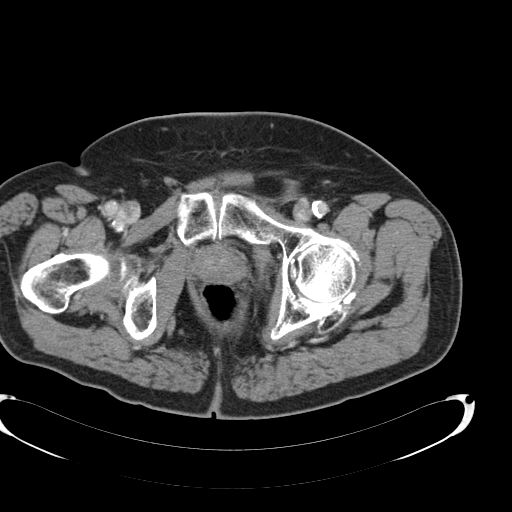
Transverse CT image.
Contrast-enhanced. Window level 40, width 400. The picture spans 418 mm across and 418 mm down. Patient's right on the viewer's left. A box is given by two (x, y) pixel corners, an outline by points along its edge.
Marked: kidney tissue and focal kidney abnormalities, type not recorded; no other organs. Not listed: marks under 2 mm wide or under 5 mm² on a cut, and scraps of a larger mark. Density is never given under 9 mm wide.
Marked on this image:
No kidney is on this slice, which lies roughly 16 cm below the level of the kidneys.